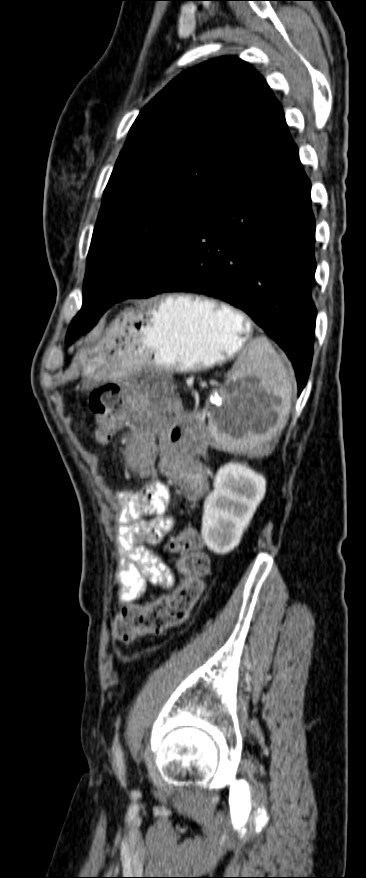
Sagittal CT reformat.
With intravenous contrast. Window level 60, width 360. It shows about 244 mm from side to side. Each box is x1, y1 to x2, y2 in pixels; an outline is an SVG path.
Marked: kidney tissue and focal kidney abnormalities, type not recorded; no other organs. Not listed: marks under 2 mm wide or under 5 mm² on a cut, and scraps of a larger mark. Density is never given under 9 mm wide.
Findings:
Left kidney x1=199 y1=461 x2=268 y2=557.